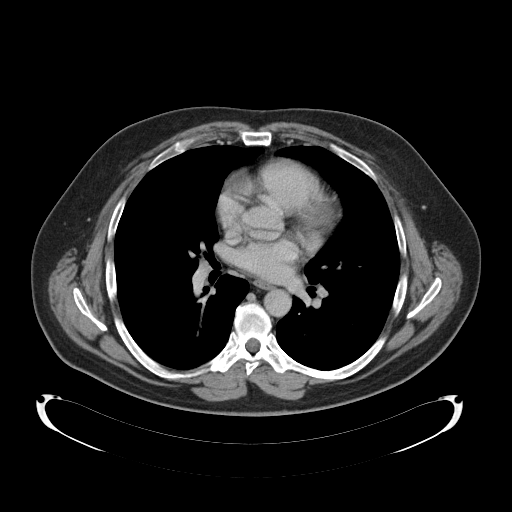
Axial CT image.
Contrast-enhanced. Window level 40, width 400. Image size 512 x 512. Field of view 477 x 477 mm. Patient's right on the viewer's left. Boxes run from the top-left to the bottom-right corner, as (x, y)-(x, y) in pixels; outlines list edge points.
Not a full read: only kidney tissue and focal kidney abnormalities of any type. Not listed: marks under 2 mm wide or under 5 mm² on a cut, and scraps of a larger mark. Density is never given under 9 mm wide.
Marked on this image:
No kidney is on this slice, which lies about 13 cm above the level of the kidneys.